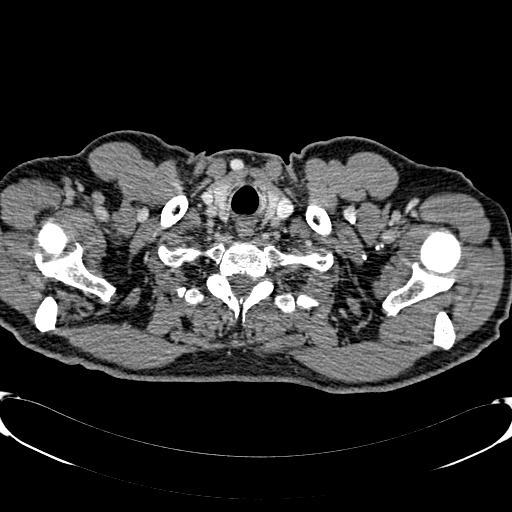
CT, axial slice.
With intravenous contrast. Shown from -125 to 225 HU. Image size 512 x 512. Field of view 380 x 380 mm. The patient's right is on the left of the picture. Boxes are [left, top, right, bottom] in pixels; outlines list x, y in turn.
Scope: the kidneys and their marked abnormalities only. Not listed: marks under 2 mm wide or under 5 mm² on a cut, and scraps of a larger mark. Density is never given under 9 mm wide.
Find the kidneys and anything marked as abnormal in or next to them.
No kidney is on this slice, which lies about 28 cm above the level of the kidneys.